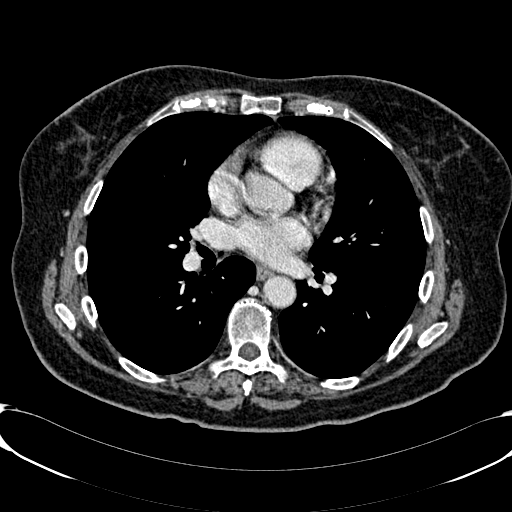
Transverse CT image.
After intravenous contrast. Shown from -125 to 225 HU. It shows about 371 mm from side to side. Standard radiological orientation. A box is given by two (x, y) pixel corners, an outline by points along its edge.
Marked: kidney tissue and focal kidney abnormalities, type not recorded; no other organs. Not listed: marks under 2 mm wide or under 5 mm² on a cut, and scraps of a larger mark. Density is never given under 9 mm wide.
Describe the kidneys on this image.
This slice is roughly 10 cm above the level of the kidneys and shows no kidney.